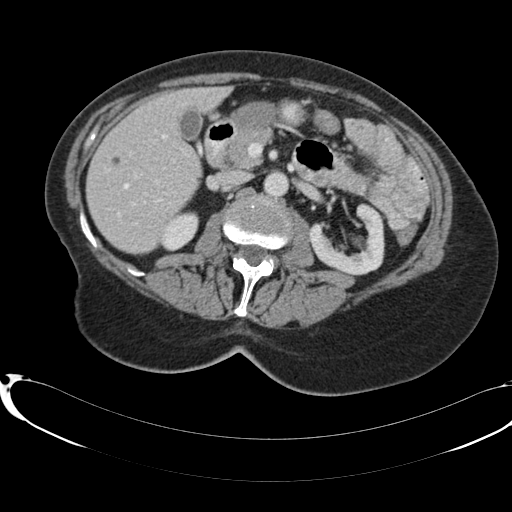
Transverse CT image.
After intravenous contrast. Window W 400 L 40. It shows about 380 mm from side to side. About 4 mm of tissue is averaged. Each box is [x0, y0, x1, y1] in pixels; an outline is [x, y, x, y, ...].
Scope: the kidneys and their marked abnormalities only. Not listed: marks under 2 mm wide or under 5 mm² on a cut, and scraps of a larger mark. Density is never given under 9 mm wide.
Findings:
Right kidney [161, 212, 200, 253], cut through its upper pole. Left kidney [308, 203, 386, 277].
No focal abnormality is marked in either kidney on this image.